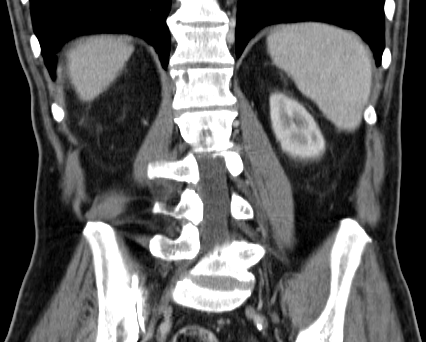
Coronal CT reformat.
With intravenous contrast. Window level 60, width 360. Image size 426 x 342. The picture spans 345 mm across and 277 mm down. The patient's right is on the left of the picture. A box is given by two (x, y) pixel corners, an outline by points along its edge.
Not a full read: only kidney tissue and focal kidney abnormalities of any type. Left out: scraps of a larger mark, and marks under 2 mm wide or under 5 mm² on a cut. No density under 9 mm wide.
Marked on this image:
The right kidney is not seen on this cut. Left kidney tissue: (267, 89)-(327, 161).